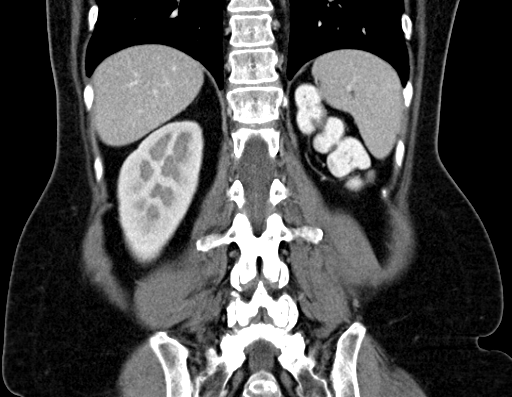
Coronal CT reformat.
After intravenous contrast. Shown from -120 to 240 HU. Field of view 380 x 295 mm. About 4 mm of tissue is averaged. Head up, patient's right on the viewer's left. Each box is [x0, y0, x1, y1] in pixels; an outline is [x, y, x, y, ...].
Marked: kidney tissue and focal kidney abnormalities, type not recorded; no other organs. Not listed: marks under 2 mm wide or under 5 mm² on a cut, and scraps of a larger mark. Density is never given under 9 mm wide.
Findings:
The right renal parenchyma is at [114, 119, 206, 267]. The left kidney is not seen on this cut.
No focal abnormality is marked in the right kidney on this image.